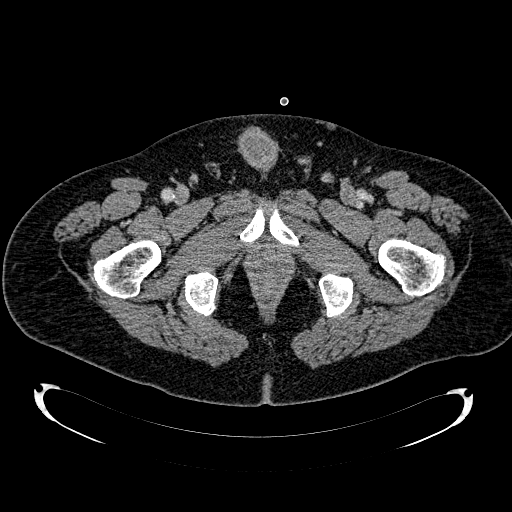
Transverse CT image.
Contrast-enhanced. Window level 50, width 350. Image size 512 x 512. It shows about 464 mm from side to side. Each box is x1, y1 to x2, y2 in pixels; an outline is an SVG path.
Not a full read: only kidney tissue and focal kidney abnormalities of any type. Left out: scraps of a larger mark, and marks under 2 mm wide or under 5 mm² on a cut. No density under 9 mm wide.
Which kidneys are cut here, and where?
The slice lies below the level of the kidneys, by roughly 23 cm; no kidney tissue is cut.
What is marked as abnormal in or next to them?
None.